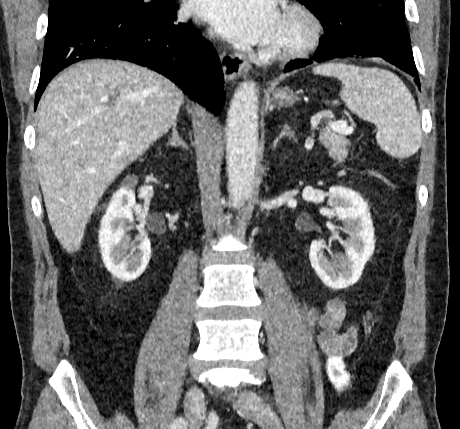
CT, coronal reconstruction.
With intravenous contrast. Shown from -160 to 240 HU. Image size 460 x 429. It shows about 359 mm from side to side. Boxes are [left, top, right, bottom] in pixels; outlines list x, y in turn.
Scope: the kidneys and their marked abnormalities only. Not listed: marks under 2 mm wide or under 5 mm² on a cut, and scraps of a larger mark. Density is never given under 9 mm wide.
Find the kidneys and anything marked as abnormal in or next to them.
The right renal parenchyma is at [98, 188, 153, 285]. The left renal parenchyma is at [308, 184, 376, 293].
The right kidney has a focal lesion of 16 mm, at [119, 174, 139, 193]; mean about 45 HU, lower than the kidney tissue beside it (about 190 HU).
No focal lesion is recorded in the left kidney on this cut.